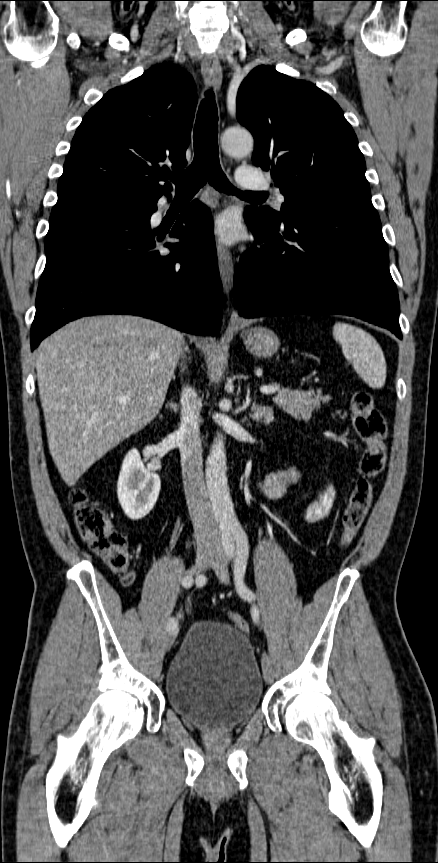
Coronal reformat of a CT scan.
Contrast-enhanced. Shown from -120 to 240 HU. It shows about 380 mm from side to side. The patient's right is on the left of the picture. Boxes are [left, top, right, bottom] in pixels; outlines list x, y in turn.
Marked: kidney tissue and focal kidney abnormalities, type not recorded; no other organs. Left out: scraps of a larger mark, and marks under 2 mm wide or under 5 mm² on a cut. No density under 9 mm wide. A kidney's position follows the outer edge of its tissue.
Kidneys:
Right kidney tissue: [115, 446, 162, 521]. The left kidney is not seen on this cut.
No focal abnormality is marked in the right kidney on this image.